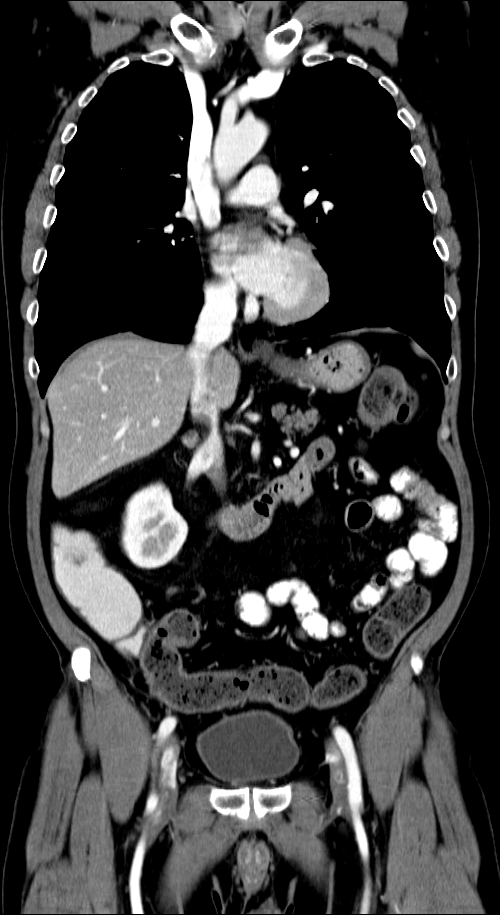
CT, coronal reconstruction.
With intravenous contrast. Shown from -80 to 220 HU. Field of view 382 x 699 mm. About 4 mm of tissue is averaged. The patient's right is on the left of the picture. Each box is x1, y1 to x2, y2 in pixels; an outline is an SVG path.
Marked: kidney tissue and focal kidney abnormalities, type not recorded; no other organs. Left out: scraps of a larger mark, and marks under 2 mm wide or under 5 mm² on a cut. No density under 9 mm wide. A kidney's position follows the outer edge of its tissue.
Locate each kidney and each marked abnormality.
Right kidney tissue: x1=121 y1=483 x2=190 y2=572. The left kidney is not seen on this cut.